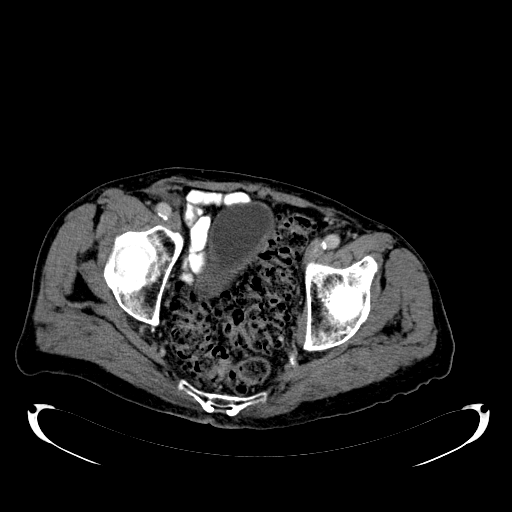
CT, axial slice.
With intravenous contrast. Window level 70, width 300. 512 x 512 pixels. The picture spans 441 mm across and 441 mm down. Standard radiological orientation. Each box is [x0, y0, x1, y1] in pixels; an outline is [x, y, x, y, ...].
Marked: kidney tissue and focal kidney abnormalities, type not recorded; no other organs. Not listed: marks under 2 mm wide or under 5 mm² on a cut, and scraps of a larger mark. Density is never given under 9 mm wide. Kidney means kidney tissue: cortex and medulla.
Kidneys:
The slice lies below the level of the kidneys, by roughly 10 cm; no kidney tissue is cut.